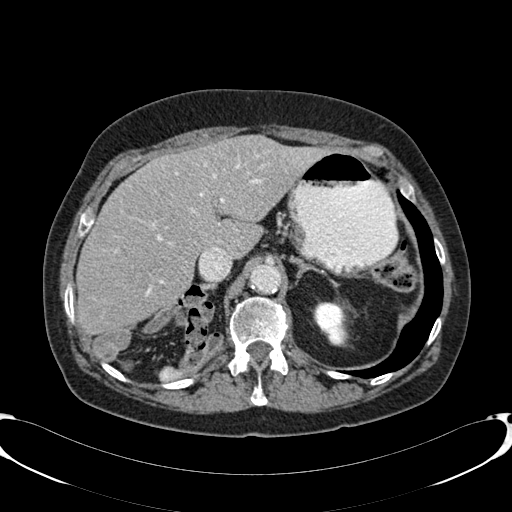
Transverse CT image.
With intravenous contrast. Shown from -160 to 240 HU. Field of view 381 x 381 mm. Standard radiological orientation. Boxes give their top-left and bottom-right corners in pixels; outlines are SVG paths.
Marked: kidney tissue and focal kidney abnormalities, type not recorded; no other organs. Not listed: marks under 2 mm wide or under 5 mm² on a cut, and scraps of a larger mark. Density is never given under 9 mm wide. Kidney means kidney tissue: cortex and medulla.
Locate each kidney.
No right kidney on this image. Left kidney tissue: x1=312 y1=300 x2=350 y2=349, at the level of its upper pole.
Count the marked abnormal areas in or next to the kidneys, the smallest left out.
None.
No focal abnormality is recorded in the left kidney on this cut.